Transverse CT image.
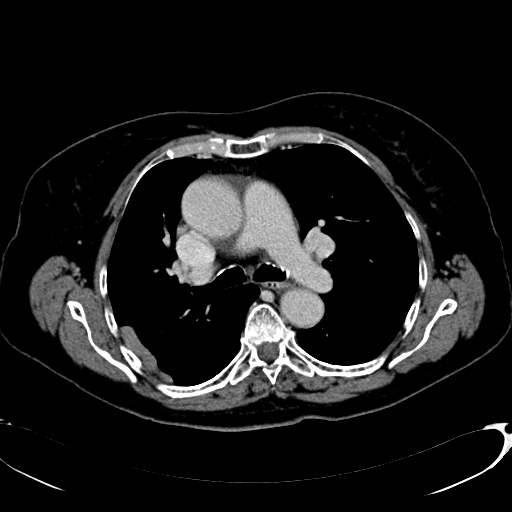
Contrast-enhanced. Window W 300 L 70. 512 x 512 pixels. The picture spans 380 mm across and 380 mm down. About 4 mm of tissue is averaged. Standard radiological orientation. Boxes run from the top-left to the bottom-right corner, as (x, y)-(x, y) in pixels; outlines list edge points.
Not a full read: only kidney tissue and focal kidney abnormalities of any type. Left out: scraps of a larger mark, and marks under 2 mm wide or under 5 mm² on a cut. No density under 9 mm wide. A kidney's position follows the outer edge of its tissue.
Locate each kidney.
No kidney is on this slice, which lies about 16 cm above the level of the kidneys.
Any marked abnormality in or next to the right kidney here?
No.
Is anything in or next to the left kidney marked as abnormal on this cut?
No.